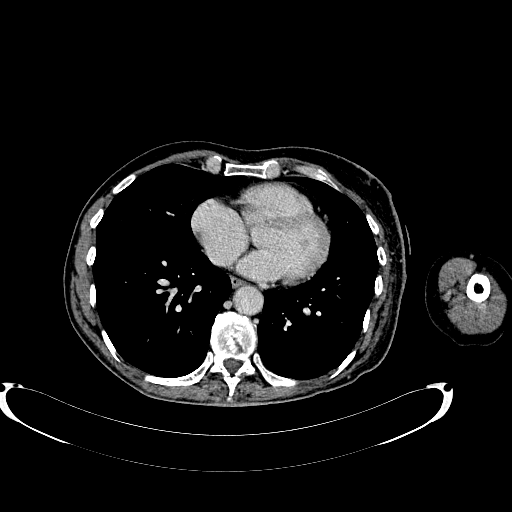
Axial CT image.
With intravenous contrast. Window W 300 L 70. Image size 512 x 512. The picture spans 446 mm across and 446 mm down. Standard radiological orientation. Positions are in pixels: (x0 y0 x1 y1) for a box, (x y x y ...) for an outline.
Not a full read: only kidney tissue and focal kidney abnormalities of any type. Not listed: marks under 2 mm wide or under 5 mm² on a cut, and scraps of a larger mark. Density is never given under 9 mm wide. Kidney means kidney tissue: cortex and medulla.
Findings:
The slice lies above the level of the kidneys, by roughly 10 cm; no kidney tissue is cut.